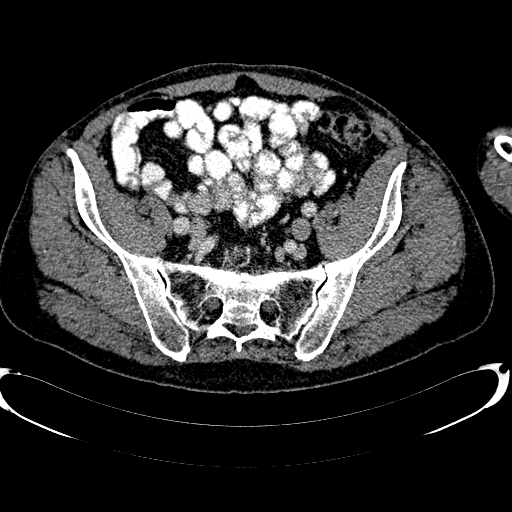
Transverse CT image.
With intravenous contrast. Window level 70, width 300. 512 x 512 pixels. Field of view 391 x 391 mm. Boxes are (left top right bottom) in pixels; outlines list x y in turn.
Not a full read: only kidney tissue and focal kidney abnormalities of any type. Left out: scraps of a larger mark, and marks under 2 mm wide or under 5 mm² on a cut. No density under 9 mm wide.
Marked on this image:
The slice lies below the level of the kidneys, by roughly 9 cm; no kidney tissue is cut.